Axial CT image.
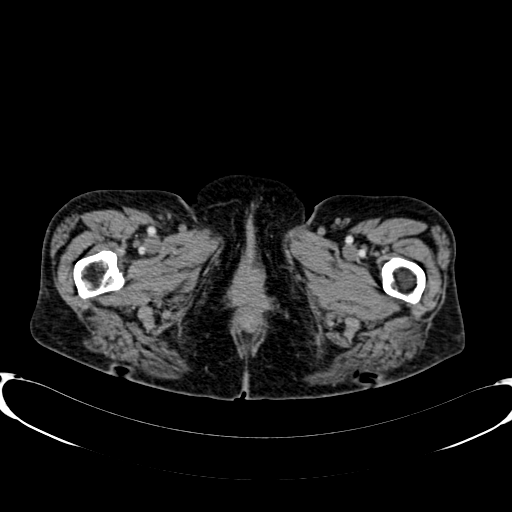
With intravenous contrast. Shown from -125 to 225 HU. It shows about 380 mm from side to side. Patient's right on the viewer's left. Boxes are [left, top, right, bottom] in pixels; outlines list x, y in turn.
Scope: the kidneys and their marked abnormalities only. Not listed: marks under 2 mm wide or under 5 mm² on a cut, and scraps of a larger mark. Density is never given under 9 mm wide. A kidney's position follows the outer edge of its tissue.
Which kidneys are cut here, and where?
This slice is about 20 cm below the level of the kidney and shows no kidney.
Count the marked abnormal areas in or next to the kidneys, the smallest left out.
None.